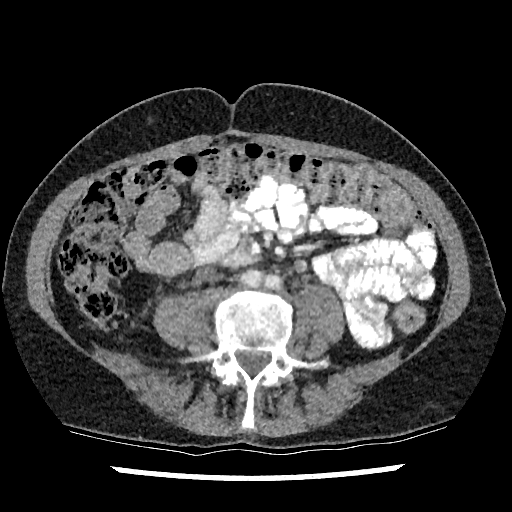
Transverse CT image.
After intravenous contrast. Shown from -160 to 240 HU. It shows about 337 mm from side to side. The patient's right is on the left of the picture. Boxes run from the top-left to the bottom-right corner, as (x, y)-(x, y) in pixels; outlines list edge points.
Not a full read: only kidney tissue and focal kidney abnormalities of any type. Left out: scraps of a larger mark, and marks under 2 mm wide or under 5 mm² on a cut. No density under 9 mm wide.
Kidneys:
The slice lies below the level of the kidneys, by less than 3 cm; no kidney tissue is cut.